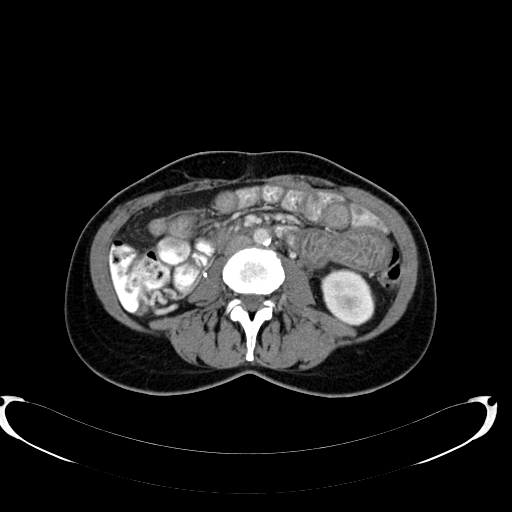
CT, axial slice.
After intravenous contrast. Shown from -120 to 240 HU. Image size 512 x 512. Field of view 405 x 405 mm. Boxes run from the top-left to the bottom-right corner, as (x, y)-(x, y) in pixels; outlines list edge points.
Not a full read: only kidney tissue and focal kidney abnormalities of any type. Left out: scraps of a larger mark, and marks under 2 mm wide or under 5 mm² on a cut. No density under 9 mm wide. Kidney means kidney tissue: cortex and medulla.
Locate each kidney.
The right kidney is not seen on this cut. The left renal parenchyma is at (322, 269)-(375, 327); the slice crosses its lower third.
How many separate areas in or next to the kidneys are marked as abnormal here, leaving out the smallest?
None.
No focal abnormality is recorded in the left kidney on this cut.